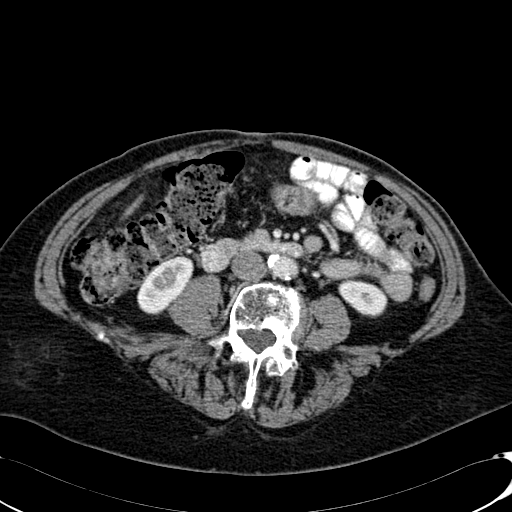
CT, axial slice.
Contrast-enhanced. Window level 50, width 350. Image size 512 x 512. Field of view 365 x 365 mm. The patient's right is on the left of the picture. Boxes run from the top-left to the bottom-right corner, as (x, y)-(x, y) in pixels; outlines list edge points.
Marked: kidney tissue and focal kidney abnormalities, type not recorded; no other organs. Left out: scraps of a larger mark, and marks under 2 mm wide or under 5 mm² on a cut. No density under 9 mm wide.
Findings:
Right kidney tissue: (135, 255)-(196, 316); the slice crosses its lower third. The left renal parenchyma is at (337, 279)-(389, 319), at the level of its lower third.
No focal abnormality is recorded in either kidney on this cut.